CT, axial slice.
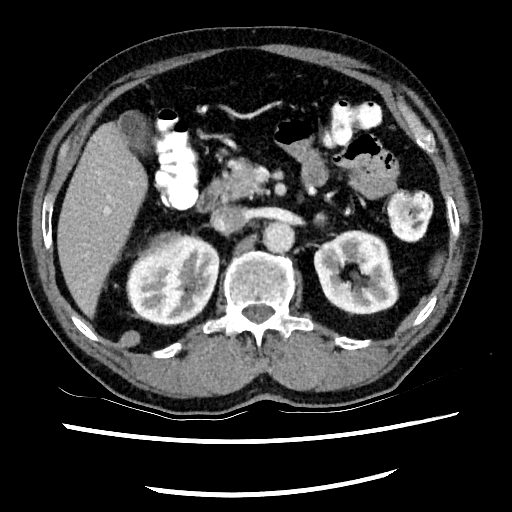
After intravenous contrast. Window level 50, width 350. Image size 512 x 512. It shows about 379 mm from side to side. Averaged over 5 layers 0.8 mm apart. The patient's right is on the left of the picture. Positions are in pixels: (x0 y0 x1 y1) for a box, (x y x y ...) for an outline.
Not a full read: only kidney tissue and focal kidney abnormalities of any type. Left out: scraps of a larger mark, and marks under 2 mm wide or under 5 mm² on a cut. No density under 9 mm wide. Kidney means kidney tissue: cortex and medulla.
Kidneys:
Right kidney tissue: outline (181 237 193 238 203 242 212 248 215 254 217 251 219 268 212 293 201 311 189 320 176 324 158 324 152 320 146 320 137 314 129 299 129 276 133 267 144 256 151 253 159 246). Left kidney tissue: outline (347 231 367 232 368 234 377 236 385 243 386 248 388 249 393 276 396 280 397 291 399 292 396 303 392 307 370 314 347 312 341 308 336 307 324 295 322 285 320 284 319 277 317 276 316 268 314 265 314 256 316 251 324 243 330 242 336 236).
2.9 x 1.0 cm mass next to the right kidney, at (143 231 180 257); probably arising from the adrenal gland; about 50 HU inside, hypodense to the adjacent parenchyma (160 HU).
No focal abnormality is marked in the left kidney on this image.